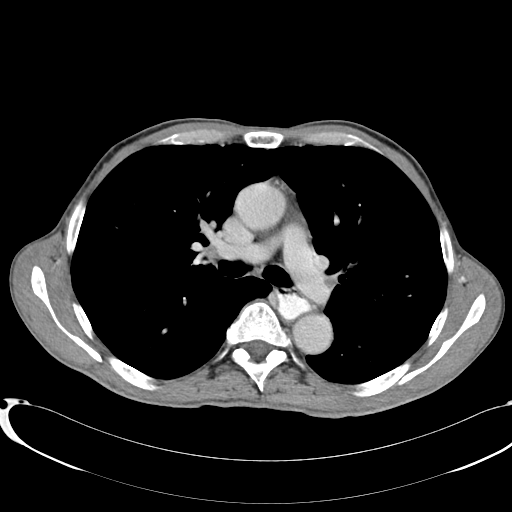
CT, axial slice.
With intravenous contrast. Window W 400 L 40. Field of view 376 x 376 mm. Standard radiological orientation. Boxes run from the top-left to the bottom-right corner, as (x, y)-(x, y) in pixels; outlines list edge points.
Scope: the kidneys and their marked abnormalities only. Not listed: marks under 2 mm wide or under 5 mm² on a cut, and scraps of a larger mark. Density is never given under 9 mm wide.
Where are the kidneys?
No kidney is on this slice, which lies about 15 cm above the level of the kidneys.
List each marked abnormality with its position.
None.